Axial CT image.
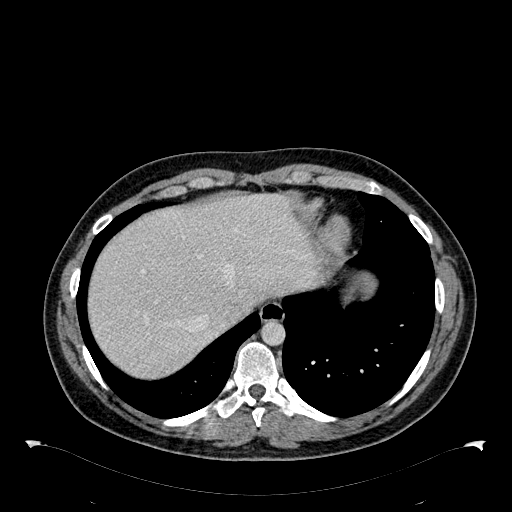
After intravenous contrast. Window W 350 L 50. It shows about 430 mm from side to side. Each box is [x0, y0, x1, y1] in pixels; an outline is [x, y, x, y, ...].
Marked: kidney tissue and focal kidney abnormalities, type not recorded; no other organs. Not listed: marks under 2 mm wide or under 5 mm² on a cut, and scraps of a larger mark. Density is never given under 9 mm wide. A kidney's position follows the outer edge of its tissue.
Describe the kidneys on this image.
The slice lies above the level of the kidneys, by about 6 cm; no kidney tissue is cut.